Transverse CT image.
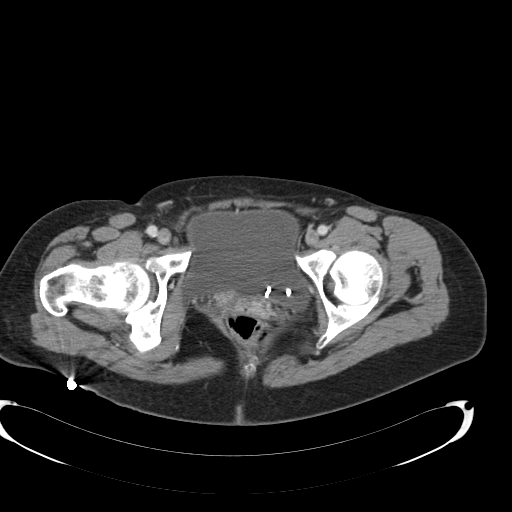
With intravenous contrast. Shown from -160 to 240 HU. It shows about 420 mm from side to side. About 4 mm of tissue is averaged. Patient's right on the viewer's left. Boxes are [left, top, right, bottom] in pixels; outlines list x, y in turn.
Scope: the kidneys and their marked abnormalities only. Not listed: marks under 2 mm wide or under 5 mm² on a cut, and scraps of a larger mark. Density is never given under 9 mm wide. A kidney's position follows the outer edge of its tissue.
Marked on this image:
The slice lies below the level of the kidneys, by roughly 19 cm; no kidney tissue is cut.